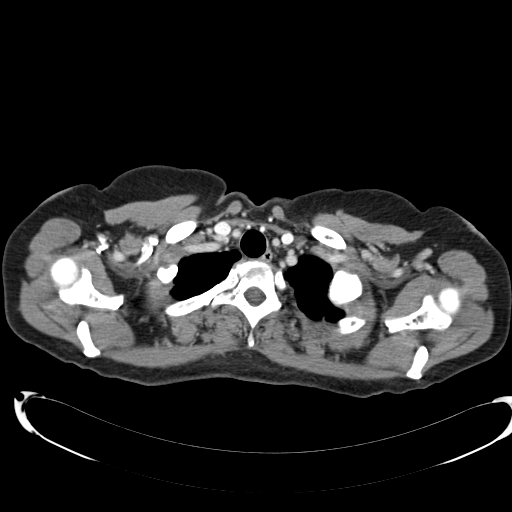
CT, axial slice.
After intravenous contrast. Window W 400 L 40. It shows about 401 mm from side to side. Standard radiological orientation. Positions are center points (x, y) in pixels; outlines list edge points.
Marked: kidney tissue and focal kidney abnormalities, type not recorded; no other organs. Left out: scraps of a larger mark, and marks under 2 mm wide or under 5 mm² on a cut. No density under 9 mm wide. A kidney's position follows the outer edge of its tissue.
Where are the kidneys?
The slice lies above the level of the kidneys, by about 27 cm; no kidney tissue is cut.
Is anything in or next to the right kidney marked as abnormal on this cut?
No.
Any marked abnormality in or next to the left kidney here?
No.